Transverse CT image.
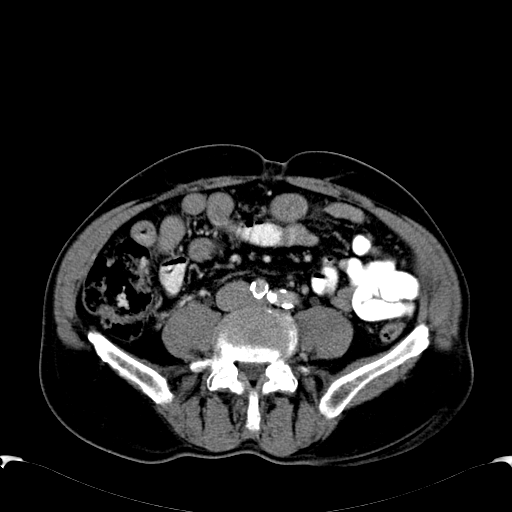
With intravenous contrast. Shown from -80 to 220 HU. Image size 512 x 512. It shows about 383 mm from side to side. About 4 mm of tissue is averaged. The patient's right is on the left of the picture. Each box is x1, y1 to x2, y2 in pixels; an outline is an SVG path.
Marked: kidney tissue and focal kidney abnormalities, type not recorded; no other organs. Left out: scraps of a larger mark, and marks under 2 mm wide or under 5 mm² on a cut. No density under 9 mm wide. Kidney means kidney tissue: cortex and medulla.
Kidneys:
No kidney is on this slice, which lies about 3 cm below the level of the kidneys.